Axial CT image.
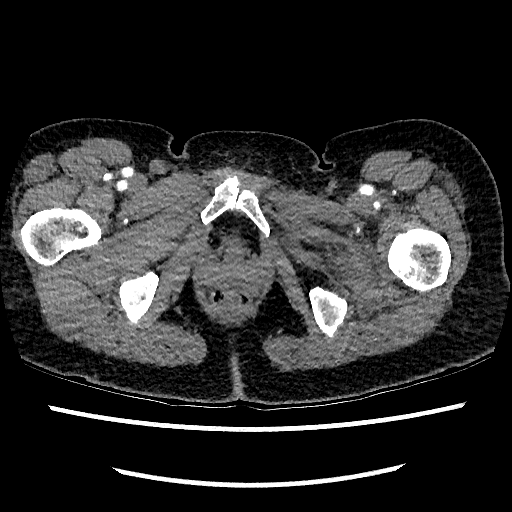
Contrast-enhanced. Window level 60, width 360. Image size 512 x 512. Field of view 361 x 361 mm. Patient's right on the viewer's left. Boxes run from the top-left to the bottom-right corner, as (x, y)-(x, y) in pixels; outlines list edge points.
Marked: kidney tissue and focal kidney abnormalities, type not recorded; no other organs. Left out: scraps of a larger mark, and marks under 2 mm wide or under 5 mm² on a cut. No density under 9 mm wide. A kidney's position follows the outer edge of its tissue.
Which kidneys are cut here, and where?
No kidney is on this slice, which lies roughly 17 cm below the level of the kidneys.
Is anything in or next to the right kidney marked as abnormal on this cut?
No.
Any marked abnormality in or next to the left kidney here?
No.